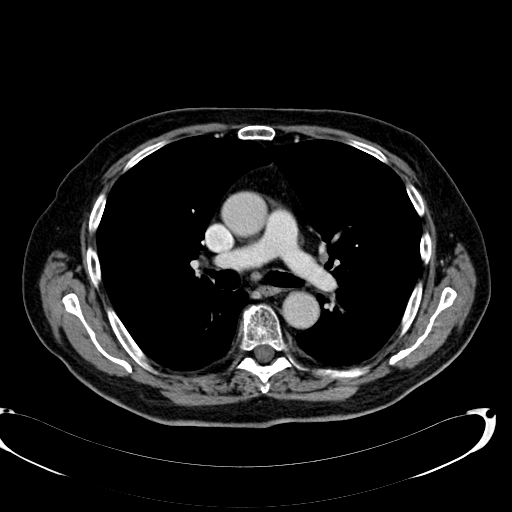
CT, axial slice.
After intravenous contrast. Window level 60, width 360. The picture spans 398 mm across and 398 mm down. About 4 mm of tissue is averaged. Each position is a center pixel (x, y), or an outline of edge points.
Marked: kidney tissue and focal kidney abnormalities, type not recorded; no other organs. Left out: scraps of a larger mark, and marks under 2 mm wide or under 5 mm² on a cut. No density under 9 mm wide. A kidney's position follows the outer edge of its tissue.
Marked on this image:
The slice lies above the level of the kidneys, by roughly 15 cm; no kidney tissue is cut.